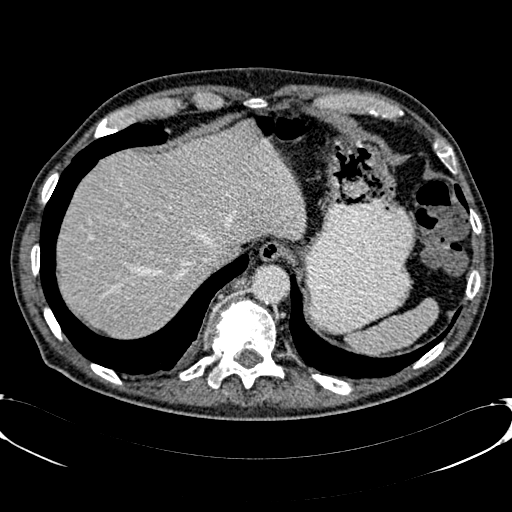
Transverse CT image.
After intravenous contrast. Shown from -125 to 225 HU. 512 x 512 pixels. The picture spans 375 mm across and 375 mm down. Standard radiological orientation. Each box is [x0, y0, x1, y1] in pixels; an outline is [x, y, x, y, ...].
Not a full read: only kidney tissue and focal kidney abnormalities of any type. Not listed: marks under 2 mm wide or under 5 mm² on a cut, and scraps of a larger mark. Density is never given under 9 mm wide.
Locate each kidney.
This slice is roughly 4 cm above the level of the kidneys and shows no kidney.
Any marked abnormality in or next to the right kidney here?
No.
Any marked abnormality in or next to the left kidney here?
No.